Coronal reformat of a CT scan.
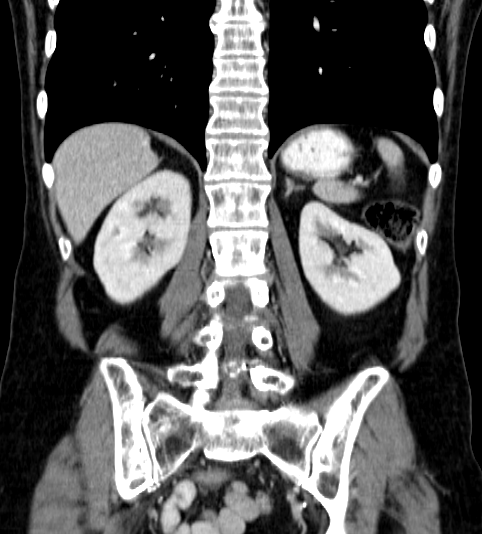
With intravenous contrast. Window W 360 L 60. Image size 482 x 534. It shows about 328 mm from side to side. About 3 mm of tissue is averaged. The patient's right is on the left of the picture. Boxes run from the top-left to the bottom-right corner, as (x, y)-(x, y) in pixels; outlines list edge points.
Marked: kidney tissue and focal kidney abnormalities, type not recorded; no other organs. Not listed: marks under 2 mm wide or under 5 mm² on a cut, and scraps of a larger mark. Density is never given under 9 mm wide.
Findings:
Right kidney tissue: outline (162, 168) (168, 168) (176, 172) (183, 173) (191, 188) (192, 211) (191, 220) (188, 228) (188, 234) (186, 238) (186, 249) (180, 257) (177, 266) (172, 269) (168, 269) (151, 289) (135, 301) (129, 303) (119, 303) (116, 302) (106, 291) (93, 265) (95, 240) (108, 210) (117, 199) (146, 179) (151, 174). Left kidney tissue: outline (310, 201) (320, 201) (351, 223) (355, 223) (356, 225) (359, 225) (361, 227) (365, 227) (378, 234) (386, 243) (391, 252) (394, 263) (400, 274) (399, 286) (383, 299) (367, 310) (360, 313) (340, 314) (328, 305) (309, 284) (301, 261) (301, 212).
No focal lesion is recorded in either kidney on this cut.